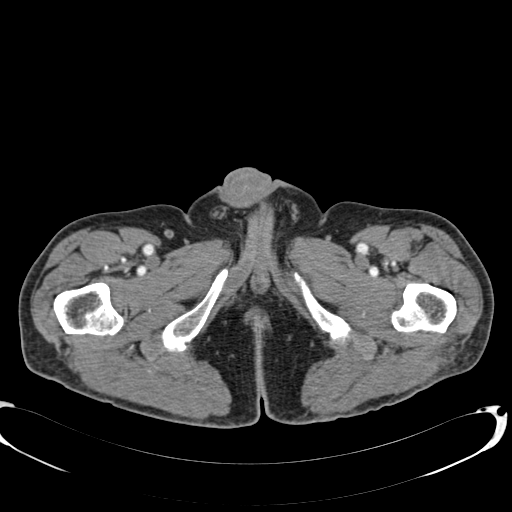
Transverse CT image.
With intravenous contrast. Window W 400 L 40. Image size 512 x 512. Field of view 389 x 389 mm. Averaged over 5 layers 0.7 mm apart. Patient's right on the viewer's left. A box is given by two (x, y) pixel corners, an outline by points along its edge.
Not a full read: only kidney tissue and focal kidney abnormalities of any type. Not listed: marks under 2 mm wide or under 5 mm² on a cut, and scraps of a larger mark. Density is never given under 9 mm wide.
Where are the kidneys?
The slice lies below the level of the kidney, by roughly 24 cm; no kidney tissue is cut.
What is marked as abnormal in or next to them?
None.